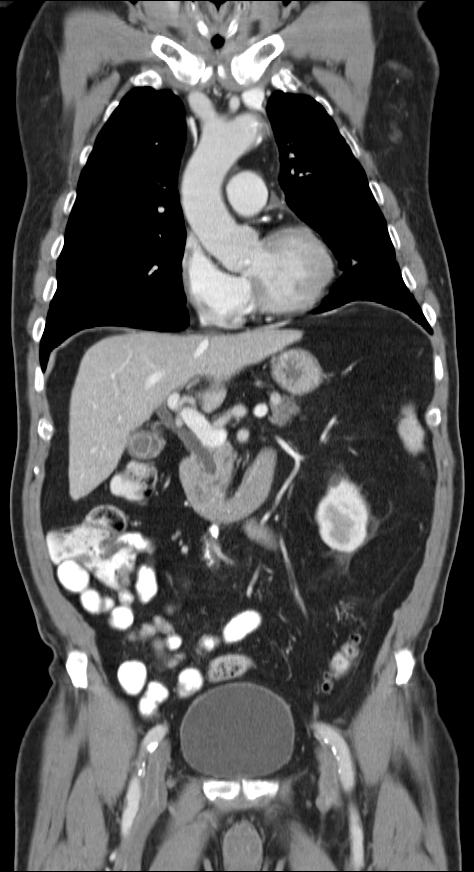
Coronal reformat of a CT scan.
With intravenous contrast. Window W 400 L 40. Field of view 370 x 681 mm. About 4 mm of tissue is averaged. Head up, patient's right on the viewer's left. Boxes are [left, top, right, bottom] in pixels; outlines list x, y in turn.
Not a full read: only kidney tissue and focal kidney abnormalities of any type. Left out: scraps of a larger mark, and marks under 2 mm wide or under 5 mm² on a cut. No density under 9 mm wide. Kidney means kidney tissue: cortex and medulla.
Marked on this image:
The right kidney is not seen on this cut. Left kidney tissue: outline [338, 476, 346, 477, 351, 483, 358, 488, 363, 497, 369, 517, 365, 540, 361, 547, 352, 555, 345, 555, 338, 551, 333, 551, 322, 539, 320, 535, 319, 525, 316, 520, 317, 509, 322, 498, 329, 488, 329, 484, 334, 487, 336, 487, 339, 483].
- 1.0 x 0.8 cm lesion of the left kidney, at [328, 474, 341, 489].